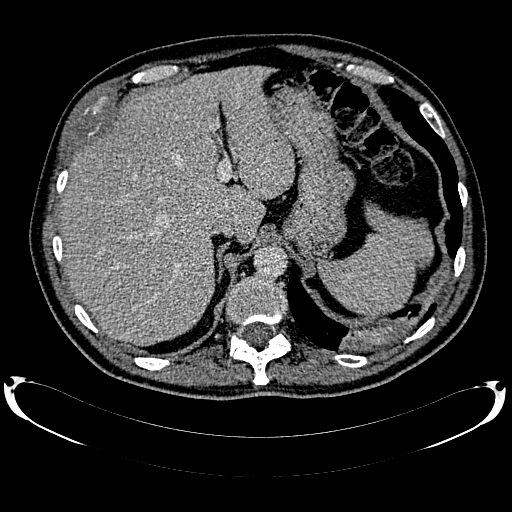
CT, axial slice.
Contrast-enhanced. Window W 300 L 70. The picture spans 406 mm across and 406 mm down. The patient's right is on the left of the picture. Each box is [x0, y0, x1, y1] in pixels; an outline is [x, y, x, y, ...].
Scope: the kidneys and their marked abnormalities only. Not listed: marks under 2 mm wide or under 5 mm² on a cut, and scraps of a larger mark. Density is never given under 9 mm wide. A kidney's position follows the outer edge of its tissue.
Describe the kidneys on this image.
This slice is less than 3 cm above the level of the kidneys and shows no kidney.